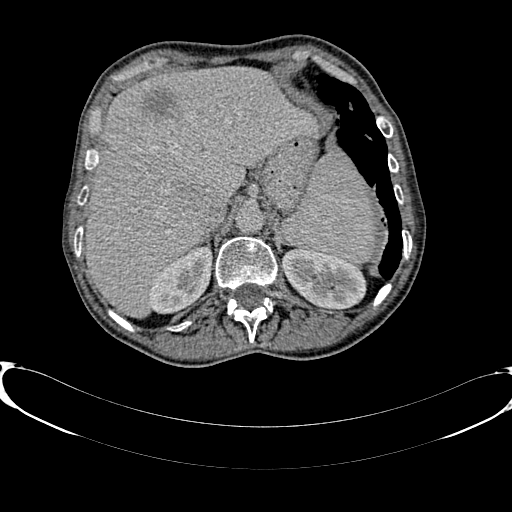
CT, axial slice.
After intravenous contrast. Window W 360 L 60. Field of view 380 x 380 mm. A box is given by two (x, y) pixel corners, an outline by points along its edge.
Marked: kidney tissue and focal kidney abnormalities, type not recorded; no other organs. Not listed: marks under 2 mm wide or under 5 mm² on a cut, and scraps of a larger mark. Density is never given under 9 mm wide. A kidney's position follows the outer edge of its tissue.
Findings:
Right kidney tissue: (148, 246)-(214, 316); the slice crosses its upper pole. Left kidney (280, 248)-(367, 312); the slice crosses its upper pole.
No focal abnormality is marked in either kidney on this image.